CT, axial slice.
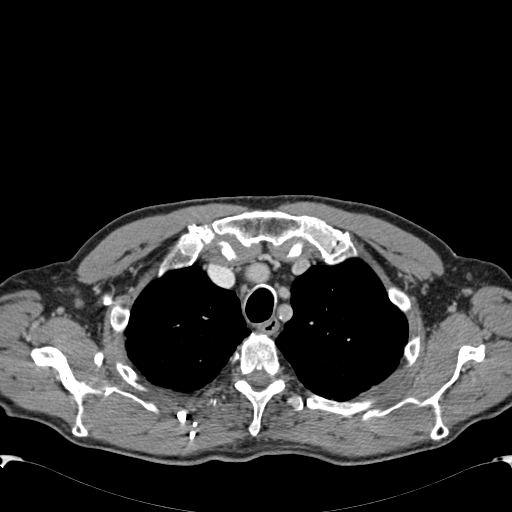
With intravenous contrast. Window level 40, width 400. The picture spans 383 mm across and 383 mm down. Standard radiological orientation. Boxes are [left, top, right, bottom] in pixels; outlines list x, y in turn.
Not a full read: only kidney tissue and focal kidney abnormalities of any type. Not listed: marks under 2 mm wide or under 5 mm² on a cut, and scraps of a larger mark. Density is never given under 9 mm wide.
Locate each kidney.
The slice lies above the level of the kidneys, by about 22 cm; no kidney tissue is cut.
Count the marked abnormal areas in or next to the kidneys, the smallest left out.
None.